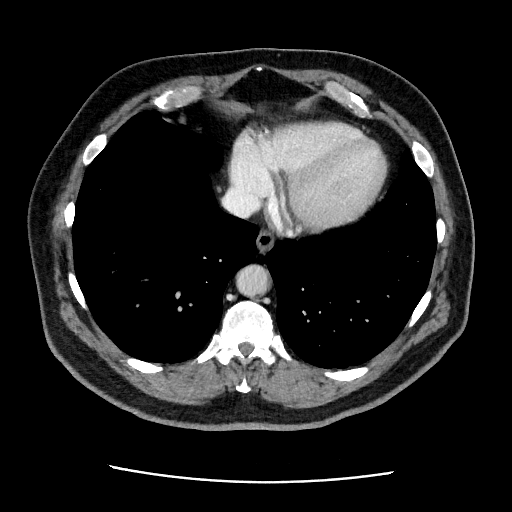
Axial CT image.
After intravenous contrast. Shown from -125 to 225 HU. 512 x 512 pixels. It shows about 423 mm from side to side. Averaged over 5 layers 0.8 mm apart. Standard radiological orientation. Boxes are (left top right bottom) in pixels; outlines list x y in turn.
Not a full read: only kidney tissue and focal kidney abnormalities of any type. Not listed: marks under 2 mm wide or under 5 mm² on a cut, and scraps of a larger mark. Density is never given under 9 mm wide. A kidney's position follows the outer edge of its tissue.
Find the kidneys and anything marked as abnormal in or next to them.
The slice lies above the level of the kidneys, by roughly 6 cm; no kidney tissue is cut.